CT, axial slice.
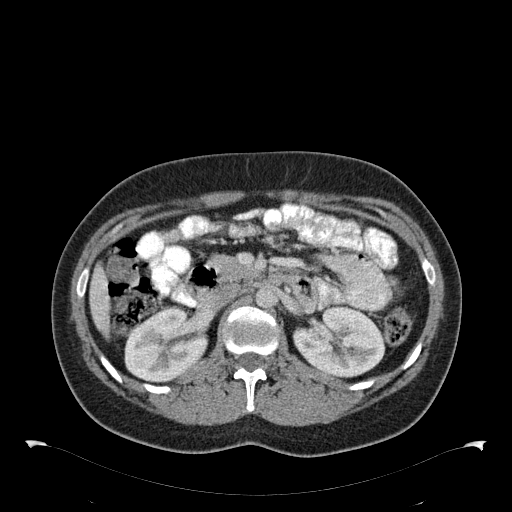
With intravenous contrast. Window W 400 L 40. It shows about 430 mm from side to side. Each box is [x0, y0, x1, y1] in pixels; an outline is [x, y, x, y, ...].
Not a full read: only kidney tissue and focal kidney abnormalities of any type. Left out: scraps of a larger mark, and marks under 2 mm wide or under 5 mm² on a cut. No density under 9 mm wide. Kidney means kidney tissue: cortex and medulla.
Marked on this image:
Right kidney tissue: outline [168, 308, 179, 308, 180, 310, 185, 312, 187, 319, 191, 320, 189, 324, 192, 328, 199, 329, 201, 332, 204, 333, 207, 338, 206, 350, 199, 360, 196, 362, 193, 368, 185, 375, 178, 376, 175, 379, 169, 381, 150, 381, 147, 379, 142, 379, 134, 375, 126, 366, 125, 355, 127, 341, 129, 340, 132, 331, 138, 325, 142, 324, 144, 321, 154, 316, 155, 314, 167, 310], at the level of its interpolar region. Left kidney tissue: outline [330, 308, 348, 308, 349, 310, 360, 312, 373, 321, 381, 332, 383, 343, 385, 344, 385, 354, 383, 355, 382, 360, 367, 373, 352, 377, 338, 377, 324, 373, 323, 371, 313, 367, 311, 364, 308, 363, 306, 359, 301, 355, 299, 350, 296, 348, 293, 338, 294, 332, 296, 329, 305, 327, 306, 329, 311, 329, 310, 330, 315, 335, 323, 337, 328, 343, 332, 345, 334, 350, 337, 352, 341, 350, 343, 347, 343, 337, 346, 334, 342, 331, 333, 331, 328, 325, 324, 323, 323, 320, 324, 312, 326, 310, 329, 310], at the level of its interpolar region.
No focal abnormality is recorded in either kidney on this cut.